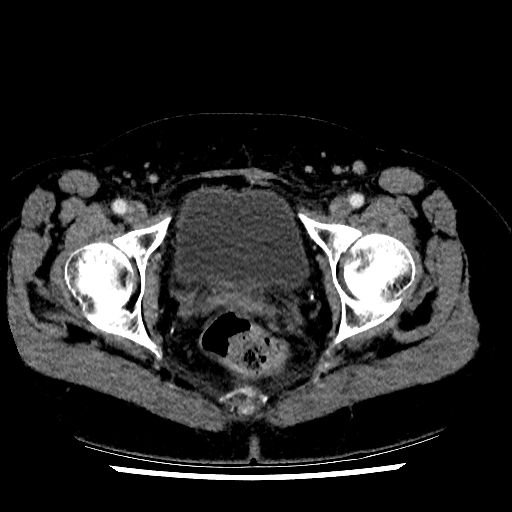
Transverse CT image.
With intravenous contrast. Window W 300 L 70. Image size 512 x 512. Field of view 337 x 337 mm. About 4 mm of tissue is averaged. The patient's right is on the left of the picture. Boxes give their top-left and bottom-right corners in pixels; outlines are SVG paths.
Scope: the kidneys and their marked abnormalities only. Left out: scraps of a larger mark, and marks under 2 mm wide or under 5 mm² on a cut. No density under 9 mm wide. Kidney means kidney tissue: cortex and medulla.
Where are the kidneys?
No kidney is on this slice, which lies about 17 cm below the level of the kidneys.
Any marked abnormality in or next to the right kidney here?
No.
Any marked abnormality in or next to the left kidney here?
No.